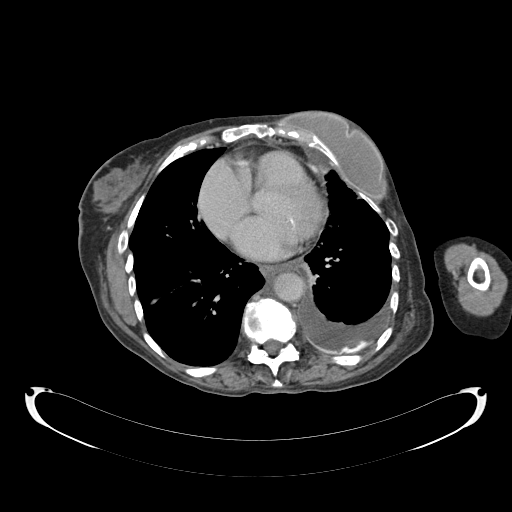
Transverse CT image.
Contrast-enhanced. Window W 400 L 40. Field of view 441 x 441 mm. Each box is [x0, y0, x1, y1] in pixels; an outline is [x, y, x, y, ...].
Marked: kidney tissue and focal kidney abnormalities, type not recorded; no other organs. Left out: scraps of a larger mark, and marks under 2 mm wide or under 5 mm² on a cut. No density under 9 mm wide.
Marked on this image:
This slice is roughly 6 cm above the level of the kidneys and shows no kidney.